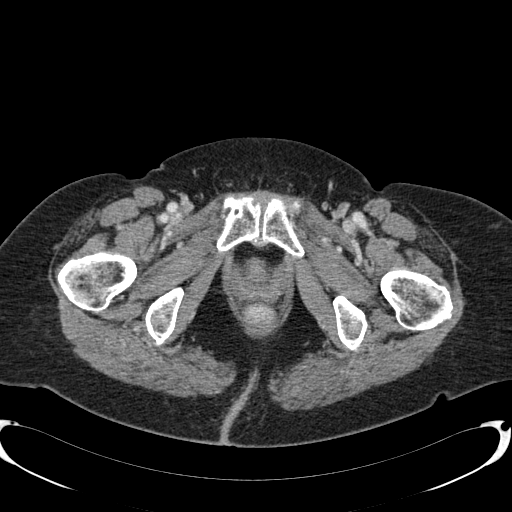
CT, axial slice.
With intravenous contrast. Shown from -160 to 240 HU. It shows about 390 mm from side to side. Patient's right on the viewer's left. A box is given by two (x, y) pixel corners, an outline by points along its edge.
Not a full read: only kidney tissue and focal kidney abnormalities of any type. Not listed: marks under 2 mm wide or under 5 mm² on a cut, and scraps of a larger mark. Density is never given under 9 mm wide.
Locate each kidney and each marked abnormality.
No kidney is on this slice, which lies about 19 cm below the level of the kidney.